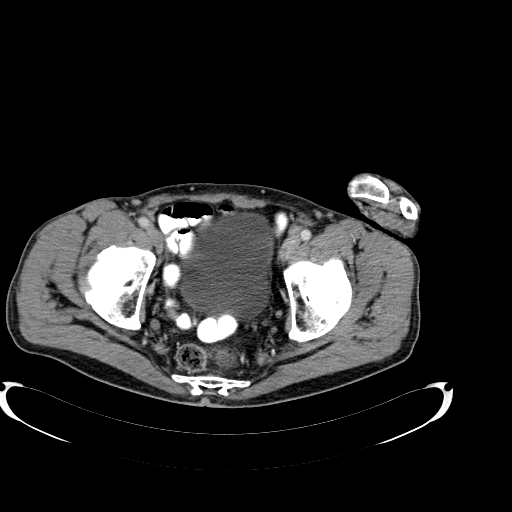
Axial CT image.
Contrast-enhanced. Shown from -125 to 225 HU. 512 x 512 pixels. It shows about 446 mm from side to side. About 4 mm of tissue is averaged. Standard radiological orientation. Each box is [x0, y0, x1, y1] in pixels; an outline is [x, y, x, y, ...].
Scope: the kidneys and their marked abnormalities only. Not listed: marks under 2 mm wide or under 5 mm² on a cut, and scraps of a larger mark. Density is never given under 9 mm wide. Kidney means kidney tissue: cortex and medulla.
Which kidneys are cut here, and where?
This slice is about 14 cm below the level of the kidneys and shows no kidney.
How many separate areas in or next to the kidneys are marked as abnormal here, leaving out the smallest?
None.